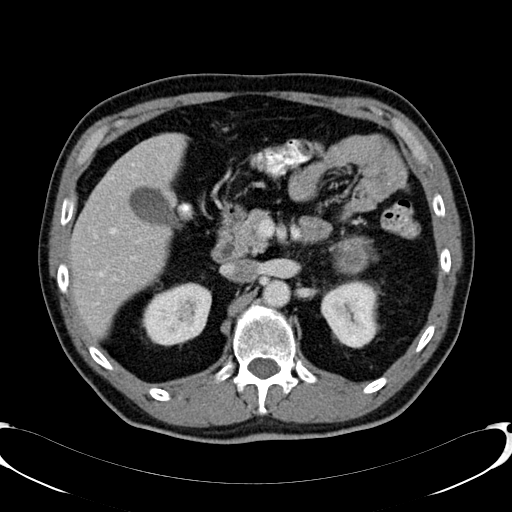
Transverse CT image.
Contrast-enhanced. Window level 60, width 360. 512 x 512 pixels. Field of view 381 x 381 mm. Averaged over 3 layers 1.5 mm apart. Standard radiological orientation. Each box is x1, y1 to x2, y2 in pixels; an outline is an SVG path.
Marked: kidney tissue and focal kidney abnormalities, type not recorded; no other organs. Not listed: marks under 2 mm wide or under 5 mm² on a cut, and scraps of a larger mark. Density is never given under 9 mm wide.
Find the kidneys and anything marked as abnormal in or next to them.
Right kidney tissue: x1=143 y1=282 x2=213 y2=348, cut through its upper pole. Left kidney x1=320 y1=281 x2=378 y2=350, at the level of its upper pole.
| Finding | Site and notes | Size | Density | Location |
|---|---|---|---|---|
| lesion, left kidney | anterior part; on this cut it lies apart from the kidney tissue, which it reaches on other slices | 3.2 x 2.8 cm | mean about 55 HU | outline M357 235L367 238L370 240L372 244L370 262L361 271L354 274H348L338 270L335 264V252L332 250V247L343 238Z |
The right kidney shows no marked lesion here.